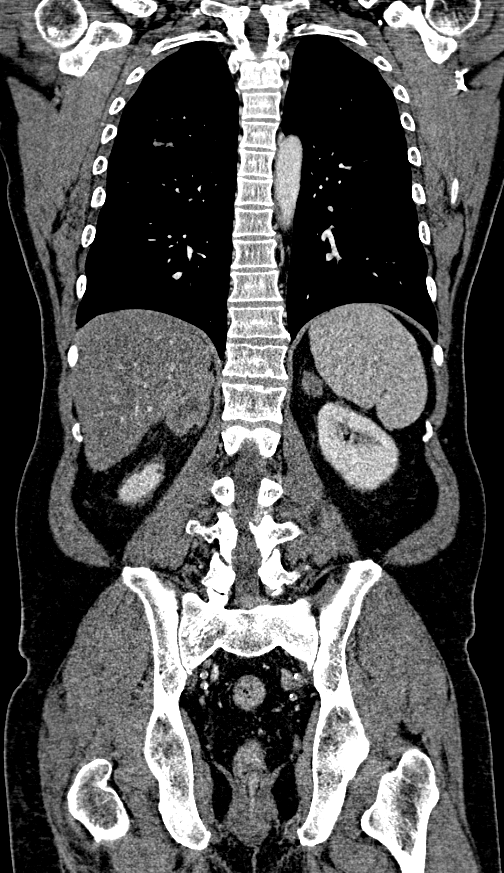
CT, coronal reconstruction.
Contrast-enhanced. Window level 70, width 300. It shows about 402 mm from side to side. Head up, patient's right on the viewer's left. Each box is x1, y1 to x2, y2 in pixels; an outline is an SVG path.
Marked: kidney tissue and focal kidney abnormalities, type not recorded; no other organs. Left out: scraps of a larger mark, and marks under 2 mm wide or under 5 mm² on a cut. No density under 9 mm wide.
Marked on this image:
The right renal parenchyma is at x1=118 y1=461 x2=164 y2=504. The left renal parenchyma is at x1=317 y1=400 x2=401 y2=490.
No focal abnormality is marked in either kidney on this image.